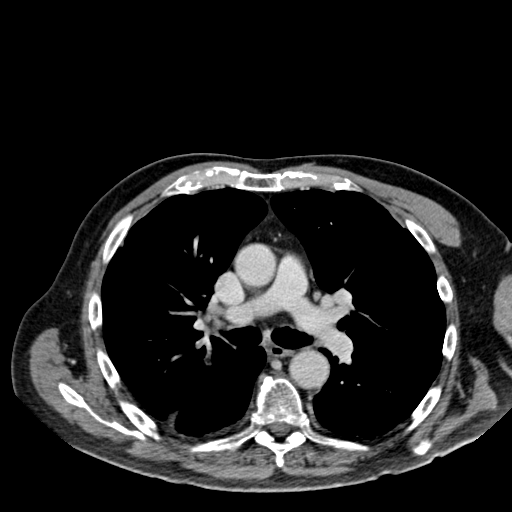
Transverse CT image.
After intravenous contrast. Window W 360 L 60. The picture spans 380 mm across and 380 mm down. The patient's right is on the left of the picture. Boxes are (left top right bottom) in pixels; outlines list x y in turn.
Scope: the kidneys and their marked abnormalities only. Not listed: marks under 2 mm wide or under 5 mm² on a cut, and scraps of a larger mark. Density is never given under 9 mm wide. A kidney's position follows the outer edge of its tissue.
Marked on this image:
The slice lies above the level of the kidney, by about 16 cm; no kidney tissue is cut.